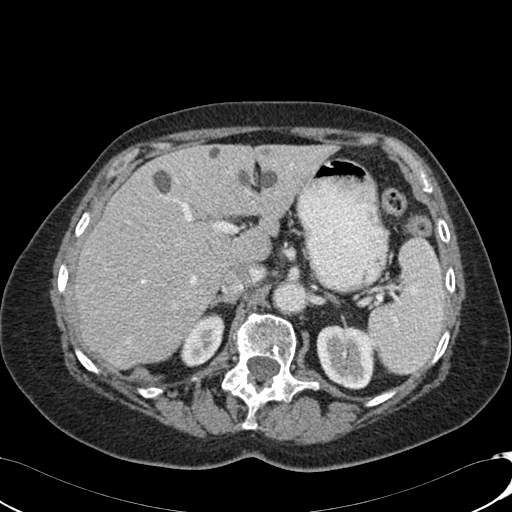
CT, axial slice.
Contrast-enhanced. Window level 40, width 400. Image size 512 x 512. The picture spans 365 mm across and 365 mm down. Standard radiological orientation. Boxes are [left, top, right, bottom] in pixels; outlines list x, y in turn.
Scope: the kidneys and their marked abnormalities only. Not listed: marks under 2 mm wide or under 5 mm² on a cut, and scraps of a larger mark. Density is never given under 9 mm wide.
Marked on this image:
Right kidney [180, 315, 225, 368]; the slice crosses its upper pole. The left renal parenchyma is at [315, 325, 375, 391]; the slice crosses its upper pole.
No focal abnormality is marked in either kidney on this image.